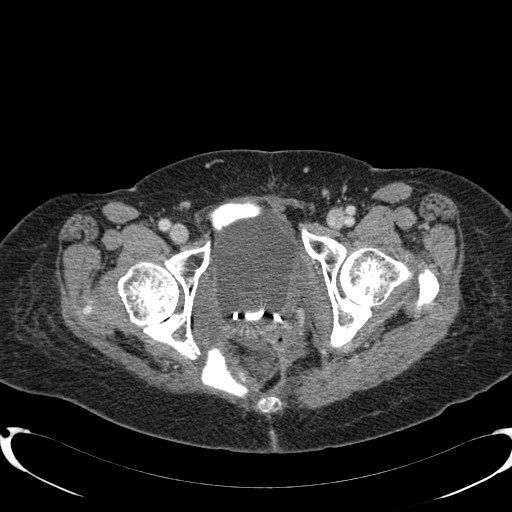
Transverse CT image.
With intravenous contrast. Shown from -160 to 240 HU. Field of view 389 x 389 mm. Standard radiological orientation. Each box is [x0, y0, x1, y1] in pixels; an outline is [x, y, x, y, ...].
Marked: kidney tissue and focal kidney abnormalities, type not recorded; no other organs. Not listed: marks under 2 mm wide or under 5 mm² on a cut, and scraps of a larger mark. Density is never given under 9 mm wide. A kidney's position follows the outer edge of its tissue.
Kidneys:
No kidney is on this slice, which lies roughly 18 cm below the level of the kidneys.